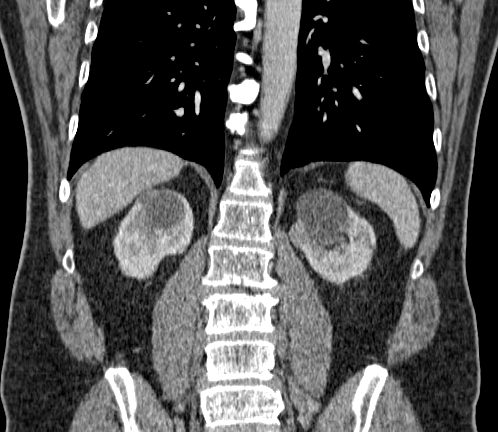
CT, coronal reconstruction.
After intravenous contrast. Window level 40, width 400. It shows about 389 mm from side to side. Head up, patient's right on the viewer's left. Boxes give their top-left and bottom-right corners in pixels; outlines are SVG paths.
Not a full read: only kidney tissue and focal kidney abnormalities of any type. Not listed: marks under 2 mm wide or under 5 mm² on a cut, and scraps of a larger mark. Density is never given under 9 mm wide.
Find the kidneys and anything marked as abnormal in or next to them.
Right kidney tissue: outline M178 194L185 196L193 213L192 238L187 248L181 253H174L168 255L158 264L151 276L143 280L132 278L124 271L115 250L116 236L123 221L133 208L136 201L139 200V202L146 208L145 213L149 216L147 220L149 223L155 225L156 228H162L166 230L164 233L165 234H173V233H169L168 230L178 226L179 225L177 221H180L185 213L184 207L178 198Z. Left kidney tissue: outline M346 205L371 225L376 236V245L371 246L369 248L373 250V254L371 263L365 271L359 276L352 278L346 282H334L332 280L324 278L315 271L301 248L305 246L304 244L309 240V238H313L321 248H323L326 242H333L335 240H339L340 232L343 225L348 220V212Z.
41 x 32 mm focal abnormality of the right kidney, upper pole, outline M140 190H170L172 192H175L181 200L185 209V215L183 216L182 220L177 222L179 226L169 231H164L160 228H155V226L150 223H147L146 222L148 216L145 214L146 209L139 203L138 200V192Z; attenuation near 10 HU, hypodense to the adjacent parenchyma (90 HU). The left kidney has a focal abnormality of 53 x 44 mm, medial upper pole, outline M311 188H327L335 192L344 200L347 207L349 220L343 226L340 233V240H336L334 242H327L326 246L324 248H320L311 238H310L308 240L309 241L303 245L305 247L295 248L289 236V229L293 227L292 225L294 223H298L300 221V218L297 215V202L302 194Z; average density 10 HU, hypodense to the adjacent parenchyma (65 HU). 5 x 4 mm focal abnormality of the left kidney, lateral part, at x1=368 y1=245 x2=377 y2=251.